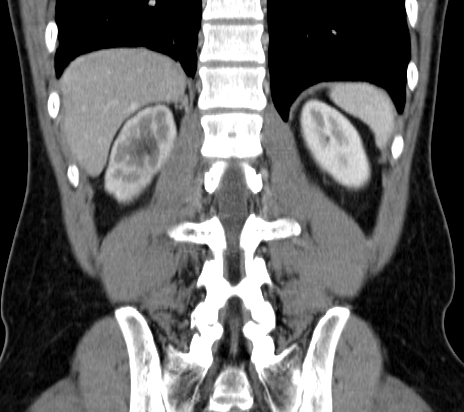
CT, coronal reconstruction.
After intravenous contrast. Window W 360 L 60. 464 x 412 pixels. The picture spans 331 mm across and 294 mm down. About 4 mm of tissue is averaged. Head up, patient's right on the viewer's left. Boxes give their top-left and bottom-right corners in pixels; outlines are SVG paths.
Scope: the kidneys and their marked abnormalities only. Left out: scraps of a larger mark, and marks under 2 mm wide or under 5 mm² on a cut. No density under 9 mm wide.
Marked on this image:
The right renal parenchyma is at x1=104 y1=103 x2=177 y2=204. Left kidney x1=300 y1=97 x2=372 y2=190.
No focal abnormality is marked in either kidney on this image.